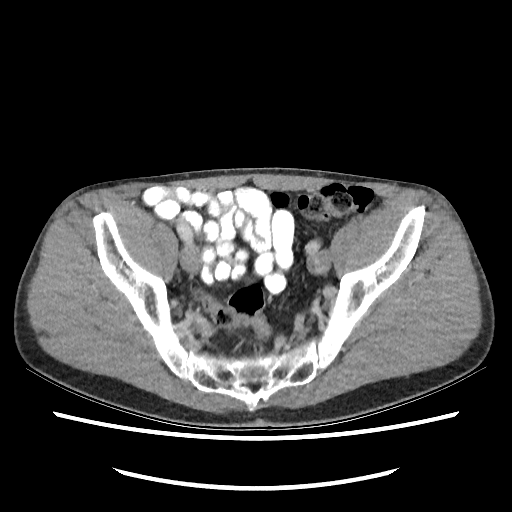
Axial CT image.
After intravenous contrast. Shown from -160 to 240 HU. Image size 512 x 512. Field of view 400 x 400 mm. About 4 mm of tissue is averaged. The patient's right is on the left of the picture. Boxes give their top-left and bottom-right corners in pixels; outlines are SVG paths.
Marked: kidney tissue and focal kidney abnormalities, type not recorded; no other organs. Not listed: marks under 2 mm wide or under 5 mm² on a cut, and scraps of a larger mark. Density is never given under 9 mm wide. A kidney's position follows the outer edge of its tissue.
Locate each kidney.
This slice is about 13 cm below the level of the kidneys and shows no kidney.
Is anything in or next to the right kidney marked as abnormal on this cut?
No.
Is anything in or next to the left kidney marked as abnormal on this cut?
No.